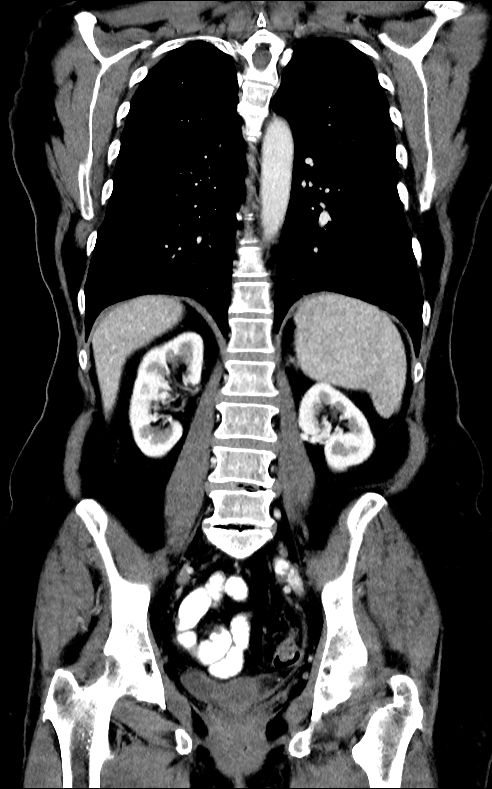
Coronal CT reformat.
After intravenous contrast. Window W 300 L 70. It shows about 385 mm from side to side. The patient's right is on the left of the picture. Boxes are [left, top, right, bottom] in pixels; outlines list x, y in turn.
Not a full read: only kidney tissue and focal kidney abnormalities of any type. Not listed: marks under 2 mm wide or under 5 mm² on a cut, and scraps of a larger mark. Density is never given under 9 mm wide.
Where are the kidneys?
Right kidney tissue: outline [186, 332, 192, 332, 198, 335, 203, 340, 204, 351, 201, 378, 198, 384, 185, 384, 184, 374, 187, 371, 185, 365, 180, 361, 176, 361, 168, 365, 167, 368, 169, 373, 162, 377, 167, 380, 167, 383, 158, 386, 159, 389, 165, 394, 162, 399, 154, 401, 151, 405, 151, 410, 156, 416, 156, 420, 152, 425, 156, 428, 163, 428, 176, 422, 181, 425, 182, 435, 167, 454, 160, 458, 152, 458, 147, 456, 137, 445, 130, 426, 131, 398, 133, 396, 133, 389, 136, 384, 136, 375, 147, 353]. Left kidney tissue: outline [318, 383, 328, 383, 349, 398, 356, 407, 364, 414, 374, 440, 374, 448, 367, 459, 364, 461, 345, 469, 333, 468, 327, 461, 325, 452, 326, 443, 324, 439, 318, 436, 308, 435, 301, 427, 299, 423, 299, 408, 302, 400, 305, 394].
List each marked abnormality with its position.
The left kidney shows no marked focal lesion here.